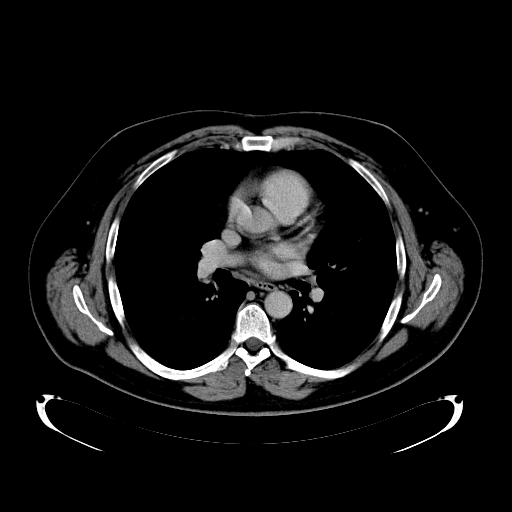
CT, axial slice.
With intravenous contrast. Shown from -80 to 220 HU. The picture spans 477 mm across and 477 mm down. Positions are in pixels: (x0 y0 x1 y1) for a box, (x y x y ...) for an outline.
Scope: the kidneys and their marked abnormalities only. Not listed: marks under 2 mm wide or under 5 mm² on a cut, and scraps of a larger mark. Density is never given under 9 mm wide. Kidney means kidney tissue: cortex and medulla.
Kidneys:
No kidney is on this slice, which lies about 14 cm above the level of the kidneys.